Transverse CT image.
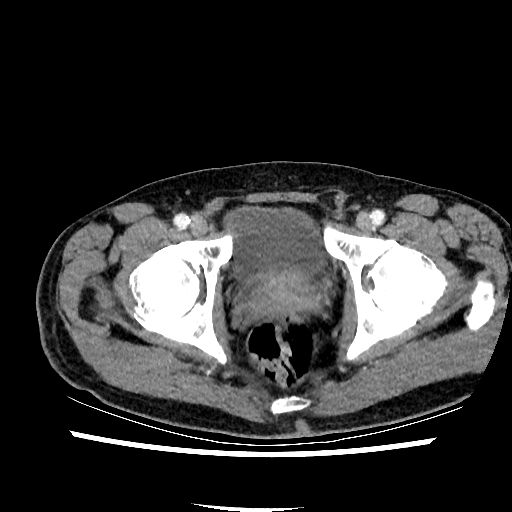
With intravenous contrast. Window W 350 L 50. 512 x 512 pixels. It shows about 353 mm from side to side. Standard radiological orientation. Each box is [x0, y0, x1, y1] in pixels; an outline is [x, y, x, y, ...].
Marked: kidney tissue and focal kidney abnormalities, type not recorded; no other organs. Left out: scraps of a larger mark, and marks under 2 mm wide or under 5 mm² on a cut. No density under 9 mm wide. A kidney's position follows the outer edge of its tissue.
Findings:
This slice is roughly 18 cm below the level of the kidneys and shows no kidney.